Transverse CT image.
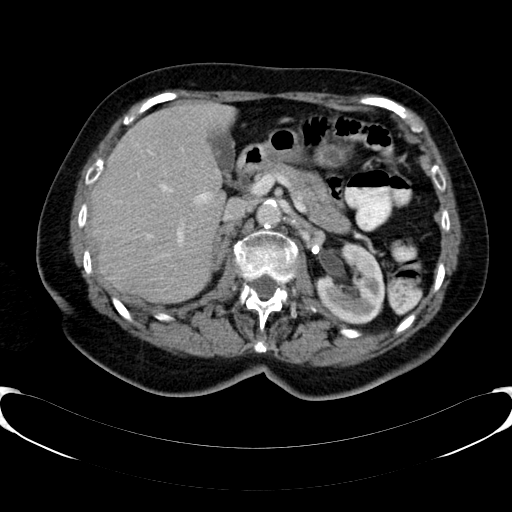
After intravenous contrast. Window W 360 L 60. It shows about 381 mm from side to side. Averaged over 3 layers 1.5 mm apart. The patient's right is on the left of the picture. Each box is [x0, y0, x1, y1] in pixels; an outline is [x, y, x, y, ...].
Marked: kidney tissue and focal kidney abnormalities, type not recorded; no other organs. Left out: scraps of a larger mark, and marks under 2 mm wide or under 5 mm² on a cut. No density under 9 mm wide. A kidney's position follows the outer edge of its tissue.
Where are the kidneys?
The right kidney is not seen on this cut. Left kidney tissue: [315, 242, 387, 325], at the level of its mid portion.
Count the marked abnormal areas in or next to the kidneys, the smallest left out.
None.
No abnormality is recorded in the left kidney on this cut.